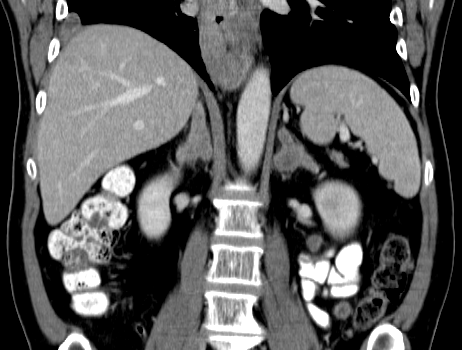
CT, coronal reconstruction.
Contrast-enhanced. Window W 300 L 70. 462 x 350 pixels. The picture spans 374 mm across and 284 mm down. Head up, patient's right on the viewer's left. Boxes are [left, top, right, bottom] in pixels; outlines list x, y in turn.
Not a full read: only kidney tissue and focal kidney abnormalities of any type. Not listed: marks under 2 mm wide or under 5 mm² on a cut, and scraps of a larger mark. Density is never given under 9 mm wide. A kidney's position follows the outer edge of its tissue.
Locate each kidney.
Right kidney [136, 172, 181, 241]. Left kidney tissue: [311, 179, 363, 241].
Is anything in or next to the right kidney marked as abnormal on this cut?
No. No focal abnormality is recorded in the right kidney on this cut.
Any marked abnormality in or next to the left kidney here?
No. The left kidney shows no marked focal abnormality here.